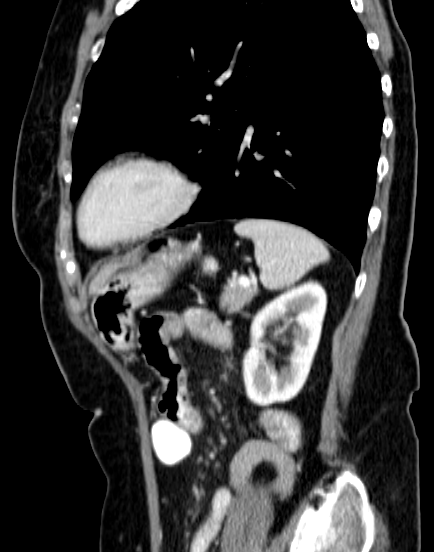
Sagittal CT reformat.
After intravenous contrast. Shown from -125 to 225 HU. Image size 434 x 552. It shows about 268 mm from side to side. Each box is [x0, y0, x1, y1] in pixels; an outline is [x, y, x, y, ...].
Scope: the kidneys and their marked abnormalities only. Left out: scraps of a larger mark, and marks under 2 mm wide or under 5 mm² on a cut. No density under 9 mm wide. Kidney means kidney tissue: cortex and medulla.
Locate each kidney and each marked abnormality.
The left renal parenchyma is at [241, 280, 329, 408].
No abnormality is recorded in the left kidney on this cut.